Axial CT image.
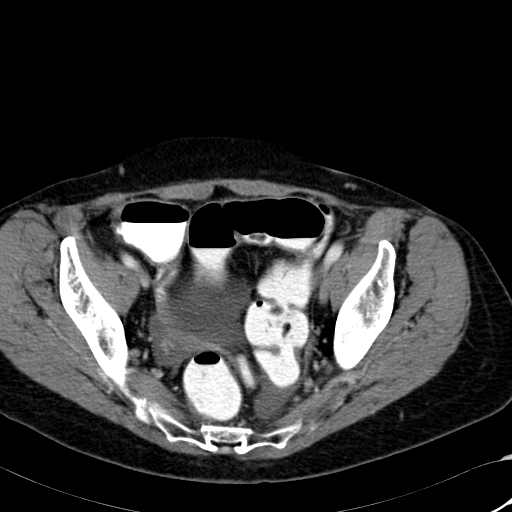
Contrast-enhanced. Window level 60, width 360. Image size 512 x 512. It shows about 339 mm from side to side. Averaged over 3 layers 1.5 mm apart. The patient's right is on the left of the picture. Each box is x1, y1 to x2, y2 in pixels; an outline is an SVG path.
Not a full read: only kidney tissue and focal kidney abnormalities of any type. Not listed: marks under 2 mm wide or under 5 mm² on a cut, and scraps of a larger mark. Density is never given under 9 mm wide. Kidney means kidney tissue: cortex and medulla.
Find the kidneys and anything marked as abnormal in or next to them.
The slice lies below the level of the kidney, by about 12 cm; no kidney tissue is cut.